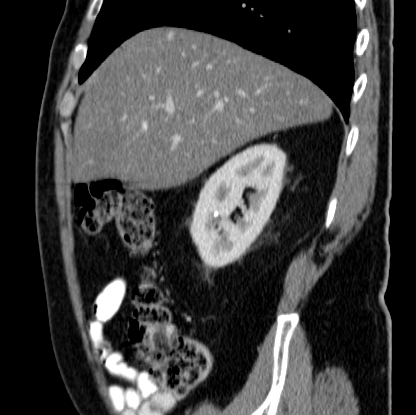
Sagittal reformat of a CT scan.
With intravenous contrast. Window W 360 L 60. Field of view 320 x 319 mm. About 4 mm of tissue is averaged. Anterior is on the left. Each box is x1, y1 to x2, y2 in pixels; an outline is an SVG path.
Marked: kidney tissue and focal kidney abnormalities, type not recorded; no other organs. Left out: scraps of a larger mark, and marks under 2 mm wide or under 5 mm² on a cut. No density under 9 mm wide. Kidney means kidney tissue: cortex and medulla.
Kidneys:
Right kidney x1=188 y1=142 x2=288 y2=270.
No focal abnormality is marked in the right kidney on this image.